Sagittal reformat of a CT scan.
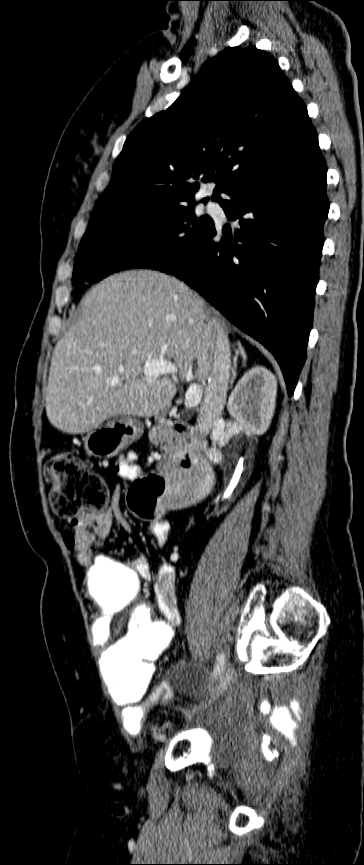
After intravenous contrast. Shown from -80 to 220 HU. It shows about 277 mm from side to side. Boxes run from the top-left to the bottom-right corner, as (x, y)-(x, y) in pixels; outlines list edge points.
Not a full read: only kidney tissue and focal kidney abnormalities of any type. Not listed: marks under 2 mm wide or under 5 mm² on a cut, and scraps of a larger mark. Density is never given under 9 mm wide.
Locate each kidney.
The right renal parenchyma is at (226, 363)-(278, 438).
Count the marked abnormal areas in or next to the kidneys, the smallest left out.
None.
No focal abnormality is marked in the right kidney on this image.